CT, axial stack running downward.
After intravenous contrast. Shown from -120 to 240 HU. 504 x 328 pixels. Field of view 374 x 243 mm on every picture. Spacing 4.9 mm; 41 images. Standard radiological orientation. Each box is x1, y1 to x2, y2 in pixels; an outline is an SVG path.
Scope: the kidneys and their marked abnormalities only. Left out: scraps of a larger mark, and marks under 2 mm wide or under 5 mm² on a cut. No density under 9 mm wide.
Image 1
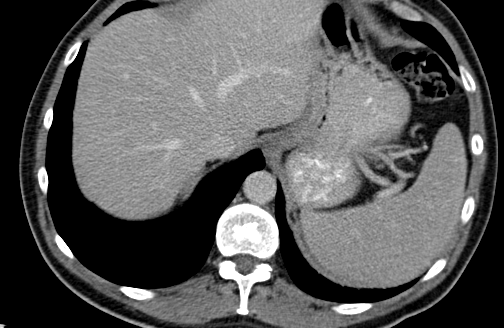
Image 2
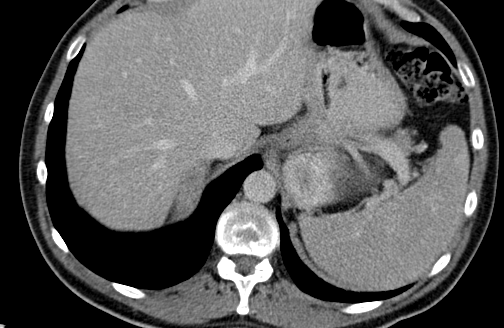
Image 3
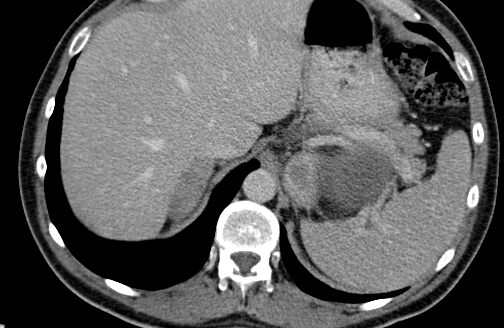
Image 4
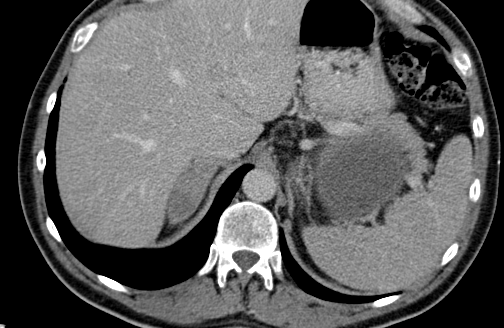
A focal abnormality on the left continues beyond image 4.
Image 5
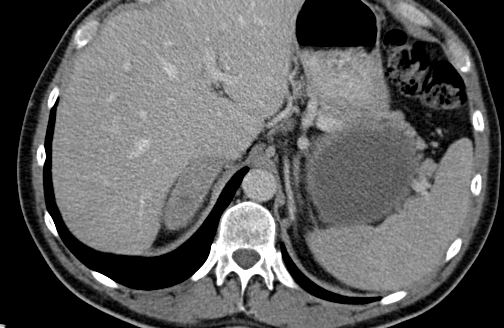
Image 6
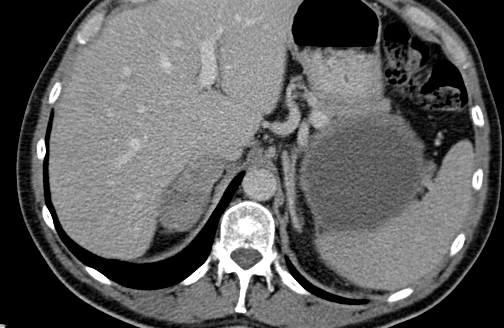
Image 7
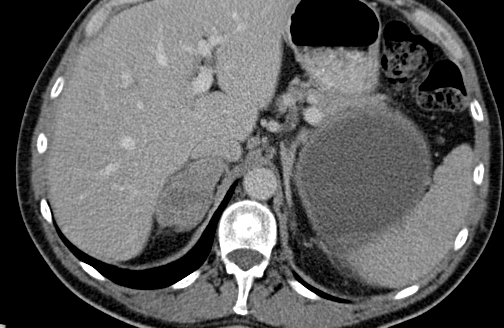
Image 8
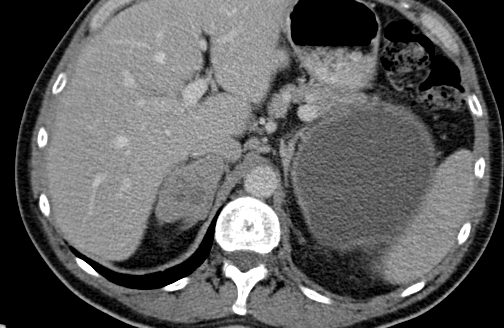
The left kidney comes into view on image 8. A focal abnormality on the left continues beyond image 8.
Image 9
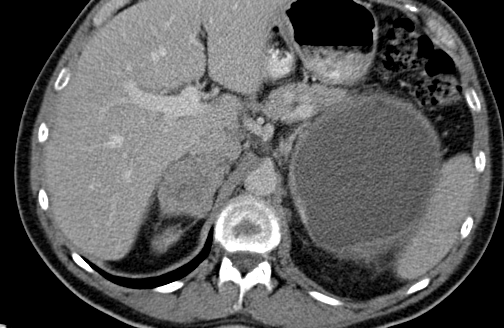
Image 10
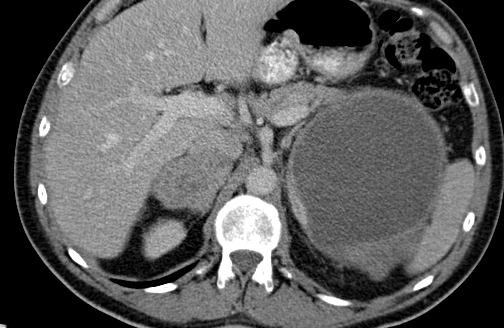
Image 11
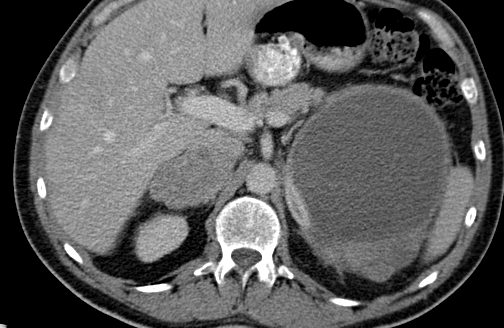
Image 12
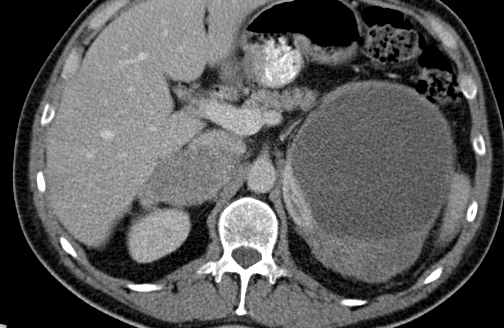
Right kidney: first seen on image 9. Image 12: right kidney x1=127 y1=208 x2=192 y2=265 and left kidney outline M291 158L292 168L310 211L312 221L318 230L327 238L334 241L350 242L388 240L399 238L421 230L436 217L430 236L425 245L414 255L402 273L391 281H378L375 283H365L339 275L332 271L325 266L305 241L299 231V228L294 218L289 211L288 204H286V195L284 190V172L286 170V163L289 161Z. A focal abnormality on the left continues beyond image 12.
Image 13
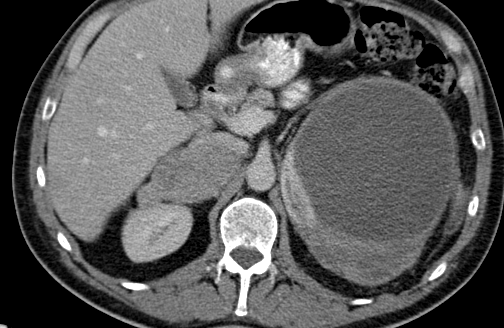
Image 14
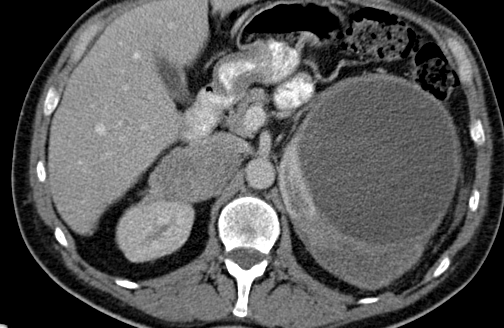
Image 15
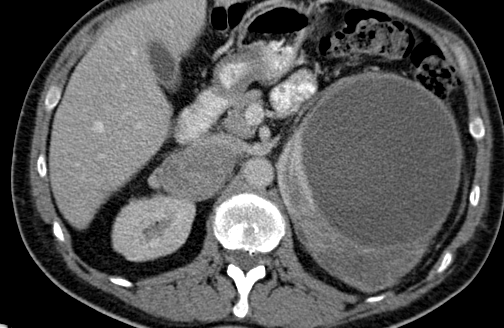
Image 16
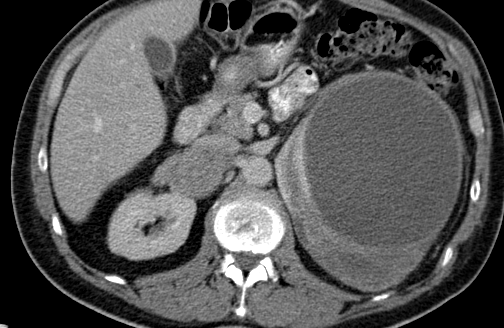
Image 15: right kidney x1=111 y1=195 x2=198 y2=264 and left kidney outline M320 91L323 92L316 102L306 121L301 137V154L307 188L319 216L330 227L351 240L374 245H387L412 242L421 239L436 231L430 246L414 269L406 277L388 285H387L390 287H385L382 290L362 291L358 287L347 284L345 280L319 264L311 257L304 249L294 231L289 219V214L286 211V205V204L284 206L283 199L278 187L277 167L282 153L302 118L303 114L308 108L313 98Z. The left kidney shows a focal abnormality that goes on past image 16.
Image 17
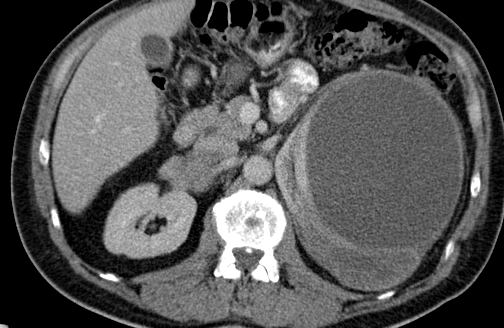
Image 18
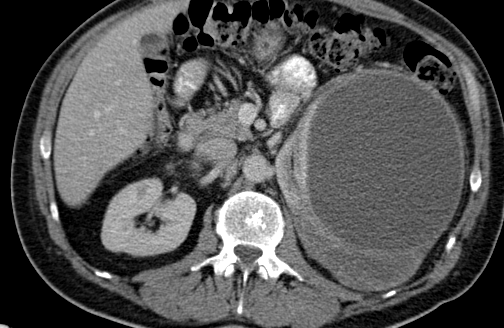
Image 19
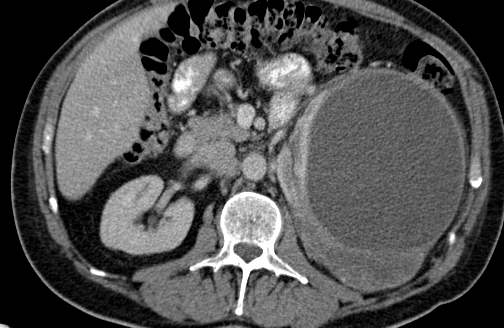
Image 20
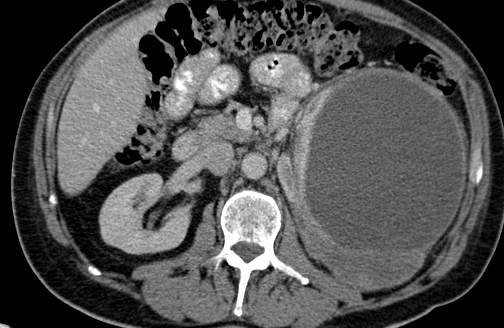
On image 20, right kidney x1=98 y1=171 x2=192 y2=255 and left kidney outline M345 73L346 75L337 81L324 95L318 106L311 125L303 170L304 201L317 220L320 228L333 240L353 251L384 256L397 252L415 250L431 244L426 255L414 271L404 281L387 289L361 290L354 288L345 283L312 257L302 241L290 206L287 201L285 190L283 189L278 176V160H280V155L284 153L287 148L288 152L289 150V139L306 107L321 87Z. The left kidney shows a focal abnormality that goes on past image 20.
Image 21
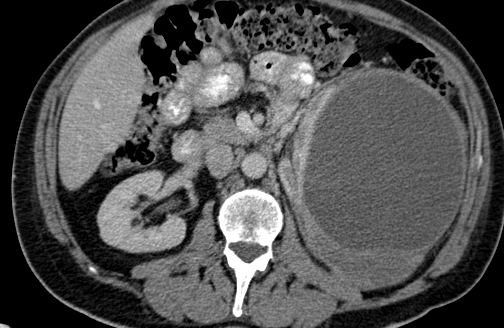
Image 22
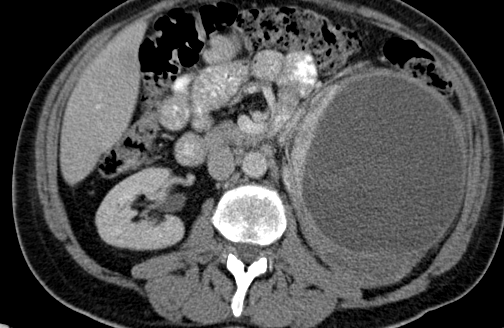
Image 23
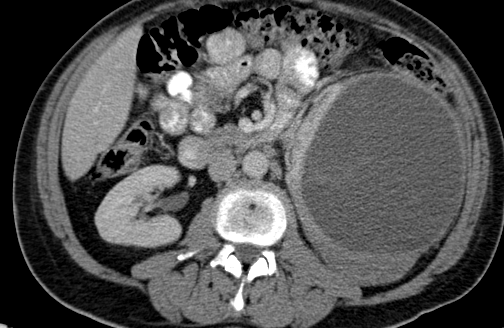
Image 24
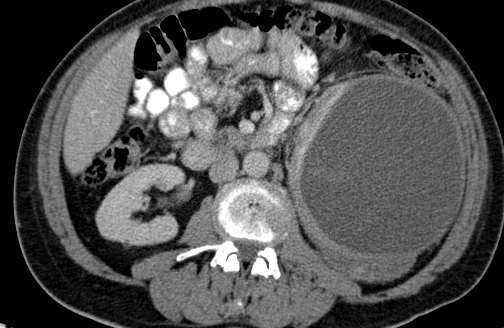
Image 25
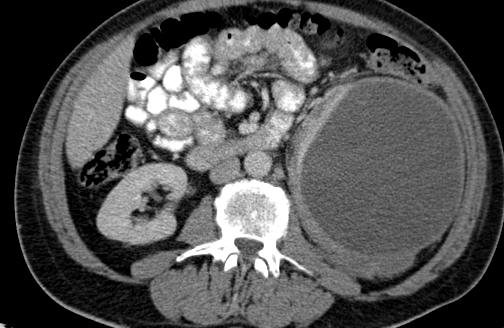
Image 21: right kidney x1=95 y1=169 x2=187 y2=252 and left kidney outline M351 72L359 73L350 77L339 85L330 94L323 104L312 128L302 170V198L304 205L311 214L321 232L331 241L352 252L368 255L386 256L415 251L429 246L426 254L416 268L404 280L385 288H358L352 286L334 274L312 253L306 243L302 229L292 209V205L287 190L284 188V185L280 178V162L282 158H284V155L287 160H288L290 137L305 107L317 90L324 84L341 74Z. The left kidney shows a focal abnormality that goes on past image 25.
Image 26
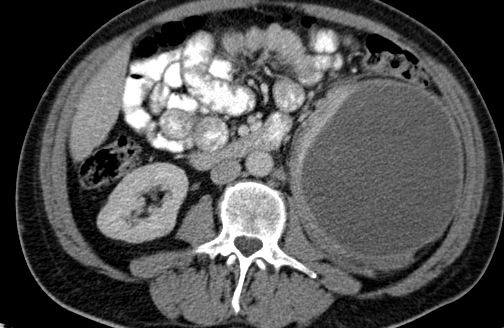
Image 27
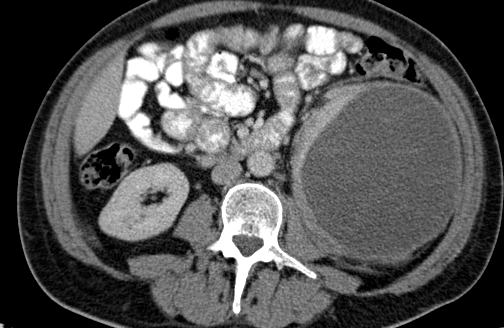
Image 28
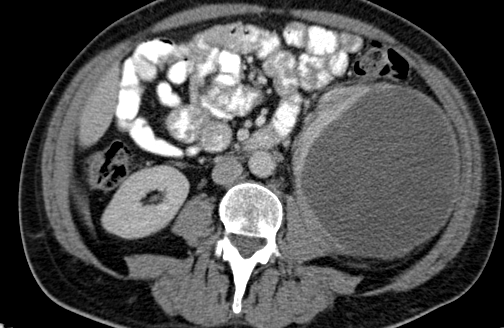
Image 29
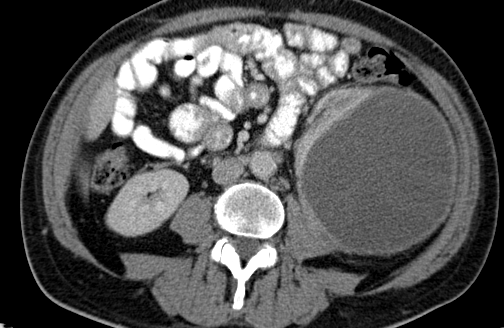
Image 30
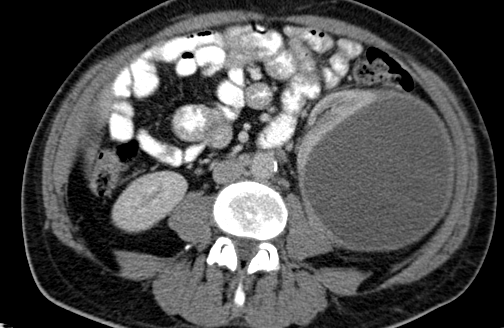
Image 26: right kidney x1=95 y1=161 x2=190 y2=243 and left kidney outline M369 78L385 79L367 82L357 85L329 117L306 151L304 163L302 166V183L307 202L316 221L333 243L346 252L371 262L388 263L403 260L393 269L388 270L364 269L338 259L325 251L313 239L300 217L293 195L290 178L291 159L294 154L296 142L303 125L318 101L325 93L331 89L353 82L363 81L364 79Z. A focal abnormality on the left continues beyond image 30.
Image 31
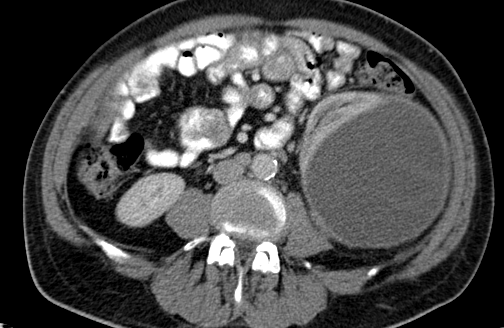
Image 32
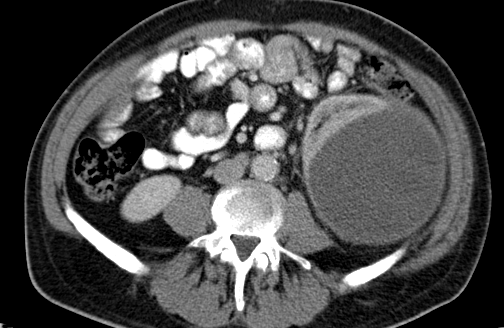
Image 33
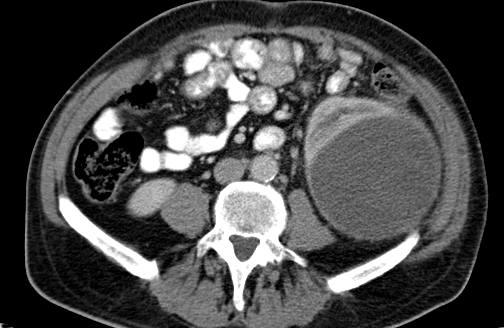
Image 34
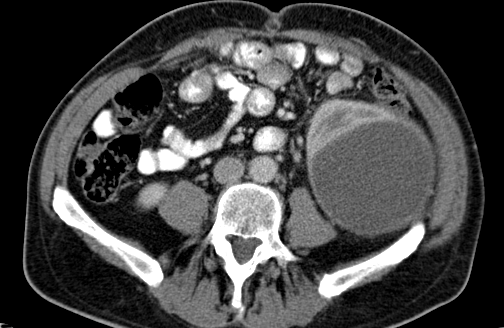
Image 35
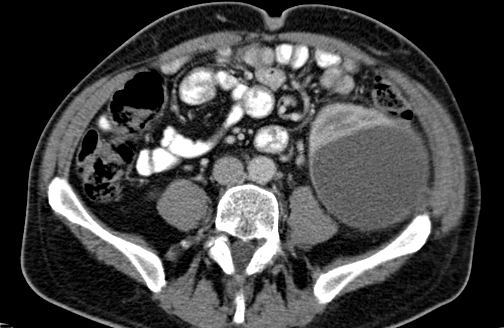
Image 31: right kidney x1=114 y1=172 x2=186 y2=228 and left kidney outline M353 92L388 93L391 94L393 99L383 101L374 108L356 114L335 127L326 136L308 162L305 172L308 202L315 216L325 230L334 238L337 240L333 241L327 238L318 228L305 202L299 177V160L303 151L306 125L311 114L318 104L327 97Z. A focal abnormality on the left continues beyond image 35. The right kidney ends on image 34.
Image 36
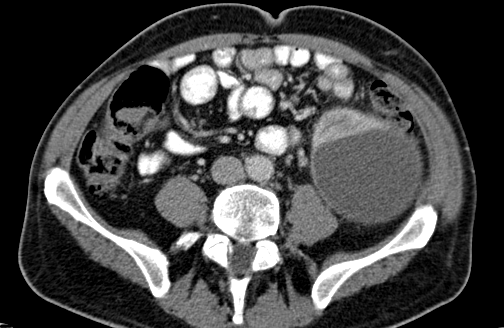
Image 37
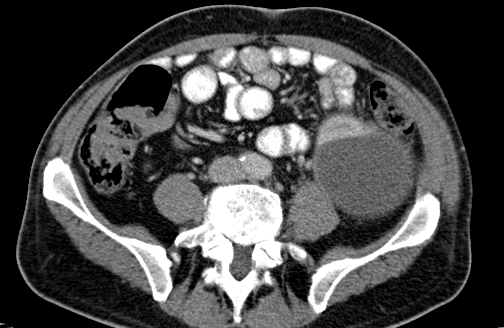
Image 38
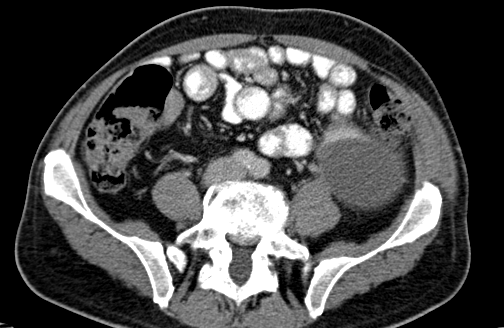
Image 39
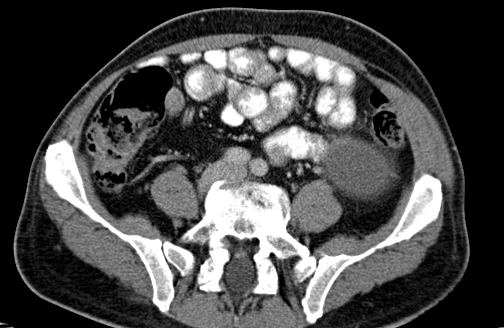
On image 38, left kidney outline M339 125H352L364 130L365 132H364L366 133L363 136L333 140L330 142L324 143L323 142L324 138L328 131L332 127Z. A focal abnormality on the left continues beyond image 39. The left kidney ends on image 38.
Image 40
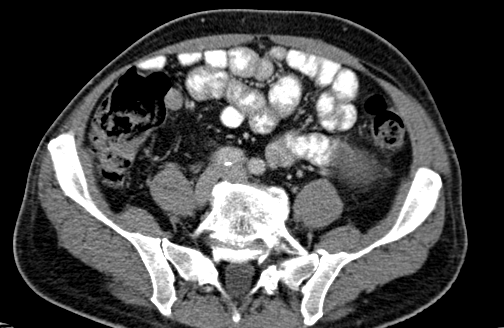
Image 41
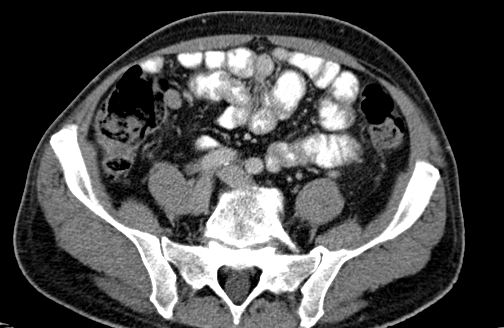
140 x 130 mm focal abnormality of the left kidney, seen from image 2 to 40; on image 20 it is at outline M372 68H388L390 70L398 72L409 73L433 89L451 107V109L459 119L460 129L463 132L464 143L466 148V183L464 187L462 200L456 210L454 218L450 223L449 227L442 231L432 243L426 246L416 250L398 252L385 256L352 251L327 236L320 229L317 221L305 205L303 191V169L308 146L310 128L318 105L324 94L336 81L347 73L358 72L361 70Z; mean about 15 HU, close to water in density.
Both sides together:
Right kidney: about 13.5 cm long, about 220 mL of kidney tissue.
Left kidney: about 340 mL of kidney tissue, one marked focal abnormality.